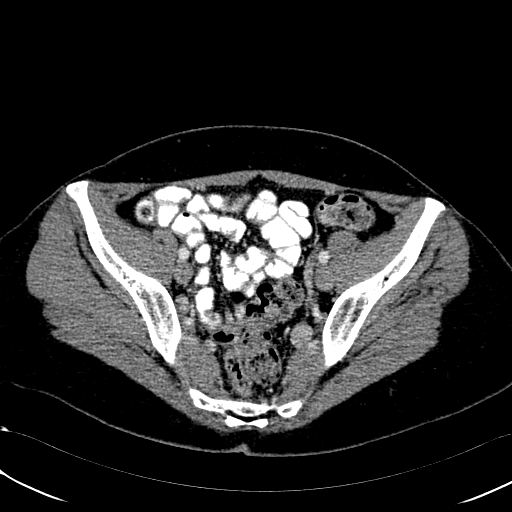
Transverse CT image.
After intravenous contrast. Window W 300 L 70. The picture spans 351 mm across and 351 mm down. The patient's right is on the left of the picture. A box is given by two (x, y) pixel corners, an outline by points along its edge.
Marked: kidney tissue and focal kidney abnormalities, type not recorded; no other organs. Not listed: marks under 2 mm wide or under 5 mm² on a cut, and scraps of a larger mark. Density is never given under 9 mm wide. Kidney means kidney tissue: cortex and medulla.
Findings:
This slice is roughly 11 cm below the level of the kidneys and shows no kidney.